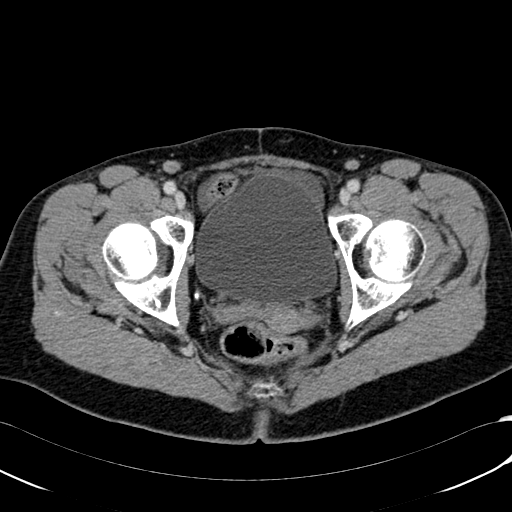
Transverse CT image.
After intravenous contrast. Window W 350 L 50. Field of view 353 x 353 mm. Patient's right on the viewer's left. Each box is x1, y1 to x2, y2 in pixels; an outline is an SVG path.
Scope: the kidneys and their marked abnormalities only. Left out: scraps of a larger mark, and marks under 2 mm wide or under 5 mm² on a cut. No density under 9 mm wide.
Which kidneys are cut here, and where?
This slice is about 16 cm below the level of the kidneys and shows no kidney.
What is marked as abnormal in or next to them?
None.